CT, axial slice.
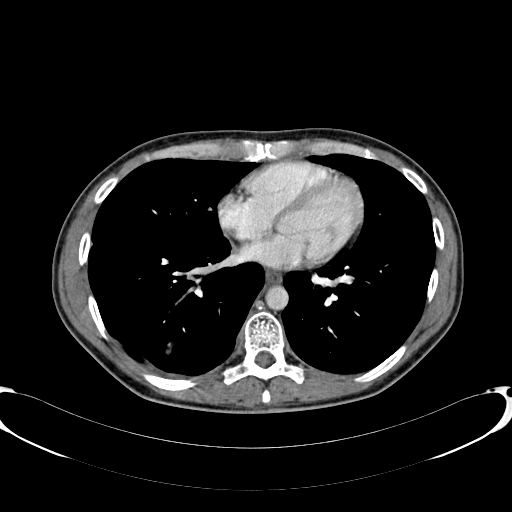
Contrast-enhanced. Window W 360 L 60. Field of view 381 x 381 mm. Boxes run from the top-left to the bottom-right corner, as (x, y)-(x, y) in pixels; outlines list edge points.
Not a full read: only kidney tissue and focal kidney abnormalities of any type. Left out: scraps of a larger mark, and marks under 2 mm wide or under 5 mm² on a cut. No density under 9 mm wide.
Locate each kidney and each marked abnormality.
This slice is roughly 9 cm above the level of the kidneys and shows no kidney.